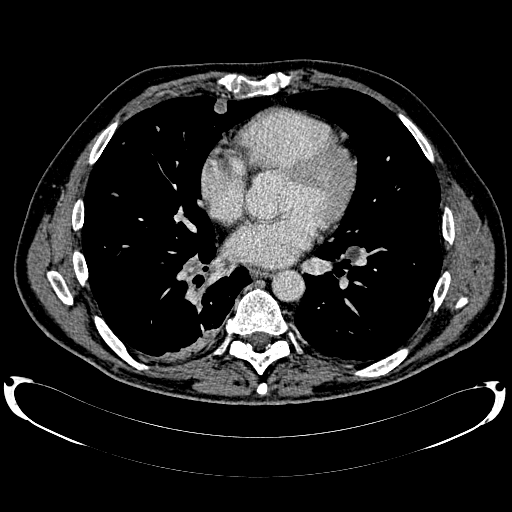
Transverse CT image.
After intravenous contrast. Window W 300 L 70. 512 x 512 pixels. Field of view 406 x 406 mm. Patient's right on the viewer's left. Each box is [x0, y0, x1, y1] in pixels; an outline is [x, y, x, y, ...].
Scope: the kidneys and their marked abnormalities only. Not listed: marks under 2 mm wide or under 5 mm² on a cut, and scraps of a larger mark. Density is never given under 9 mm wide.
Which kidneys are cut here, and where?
This slice is roughly 12 cm above the level of the kidneys and shows no kidney.
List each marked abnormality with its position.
None.